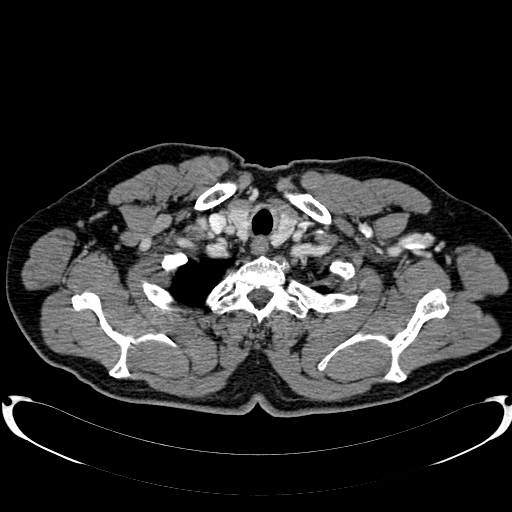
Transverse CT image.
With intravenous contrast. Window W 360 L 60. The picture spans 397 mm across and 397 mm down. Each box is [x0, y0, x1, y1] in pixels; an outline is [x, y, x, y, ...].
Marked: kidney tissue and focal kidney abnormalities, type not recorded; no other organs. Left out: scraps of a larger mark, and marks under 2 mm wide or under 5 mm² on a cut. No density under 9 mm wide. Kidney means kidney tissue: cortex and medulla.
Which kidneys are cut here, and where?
The slice lies above the level of the kidneys, by about 27 cm; no kidney tissue is cut.
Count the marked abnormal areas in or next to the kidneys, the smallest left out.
None.